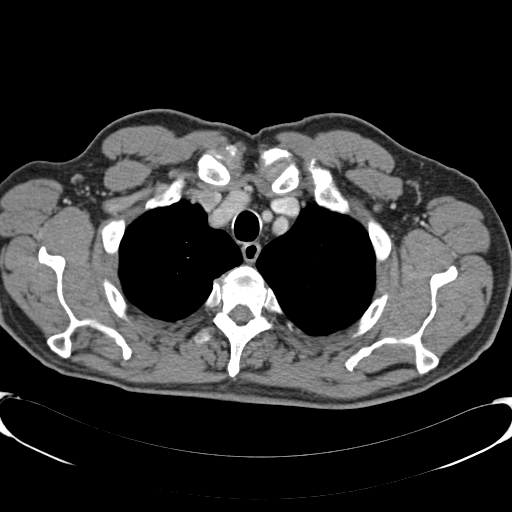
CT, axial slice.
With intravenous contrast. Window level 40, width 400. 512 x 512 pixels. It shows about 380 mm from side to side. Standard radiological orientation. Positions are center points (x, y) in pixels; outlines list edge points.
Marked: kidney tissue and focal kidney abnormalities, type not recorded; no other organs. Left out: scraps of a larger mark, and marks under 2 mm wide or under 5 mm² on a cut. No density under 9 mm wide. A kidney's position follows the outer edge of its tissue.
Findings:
This slice is roughly 24 cm above the level of the kidneys and shows no kidney.